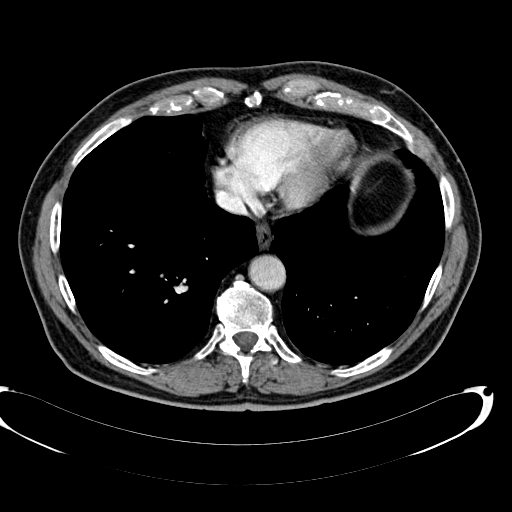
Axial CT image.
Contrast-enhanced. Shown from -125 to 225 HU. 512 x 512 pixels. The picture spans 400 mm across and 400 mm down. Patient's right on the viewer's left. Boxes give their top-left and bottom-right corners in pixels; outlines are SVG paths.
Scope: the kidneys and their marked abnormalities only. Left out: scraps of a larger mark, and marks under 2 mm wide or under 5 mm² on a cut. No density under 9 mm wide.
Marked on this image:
No kidney is on this slice, which lies about 9 cm above the level of the kidney.